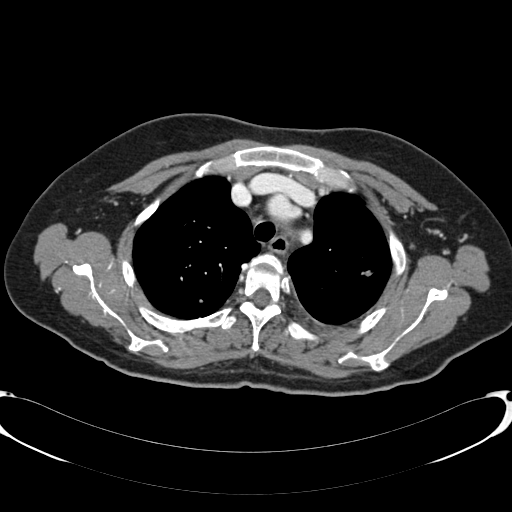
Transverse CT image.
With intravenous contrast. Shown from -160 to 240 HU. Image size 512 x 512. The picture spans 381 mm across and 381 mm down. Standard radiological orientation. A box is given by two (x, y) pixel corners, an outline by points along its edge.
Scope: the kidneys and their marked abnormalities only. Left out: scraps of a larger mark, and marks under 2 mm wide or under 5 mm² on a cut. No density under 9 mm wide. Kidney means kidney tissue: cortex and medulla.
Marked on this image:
This slice is about 17 cm above the level of the kidneys and shows no kidney.